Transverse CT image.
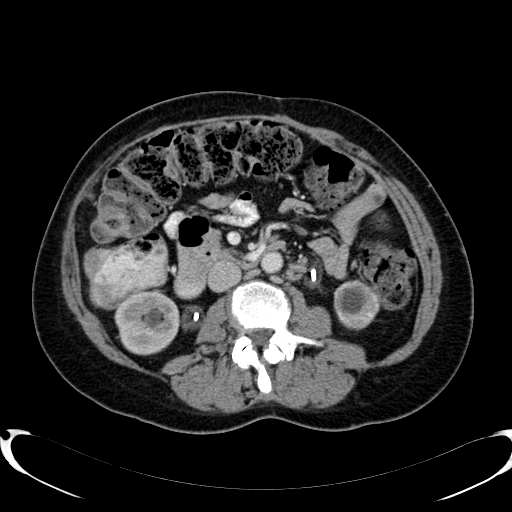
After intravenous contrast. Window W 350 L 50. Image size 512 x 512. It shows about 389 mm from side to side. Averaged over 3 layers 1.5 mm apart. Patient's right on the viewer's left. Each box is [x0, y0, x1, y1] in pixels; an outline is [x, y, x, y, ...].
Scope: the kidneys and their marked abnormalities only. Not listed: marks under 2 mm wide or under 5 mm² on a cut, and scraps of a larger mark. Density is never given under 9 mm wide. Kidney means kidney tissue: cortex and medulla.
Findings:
Right kidney [114, 290, 181, 356]; the slice crosses its lower pole. Left kidney tissue: [333, 279, 382, 331]; the slice crosses its lower pole.
No focal lesion is recorded in either kidney on this cut.